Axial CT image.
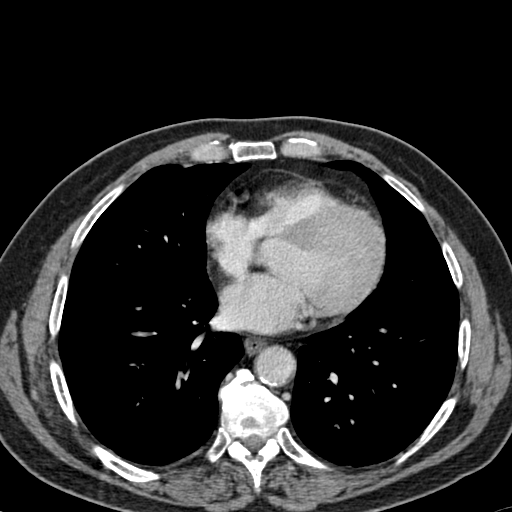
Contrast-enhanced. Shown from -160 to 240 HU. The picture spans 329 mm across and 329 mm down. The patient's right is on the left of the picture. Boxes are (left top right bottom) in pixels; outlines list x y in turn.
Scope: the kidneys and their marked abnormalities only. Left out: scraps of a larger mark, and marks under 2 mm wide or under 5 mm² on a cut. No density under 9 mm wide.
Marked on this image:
The slice lies above the level of the kidneys, by about 8 cm; no kidney tissue is cut.